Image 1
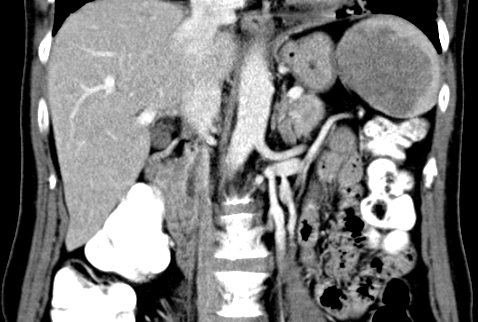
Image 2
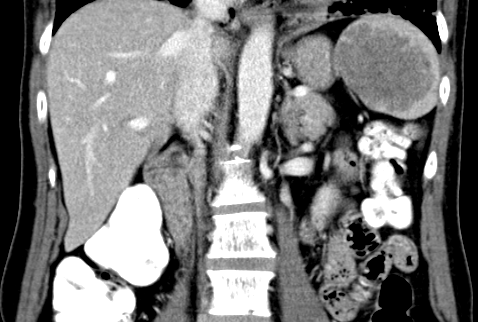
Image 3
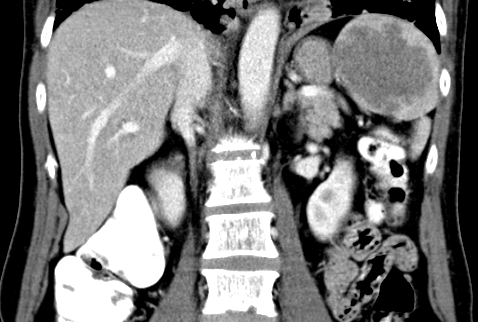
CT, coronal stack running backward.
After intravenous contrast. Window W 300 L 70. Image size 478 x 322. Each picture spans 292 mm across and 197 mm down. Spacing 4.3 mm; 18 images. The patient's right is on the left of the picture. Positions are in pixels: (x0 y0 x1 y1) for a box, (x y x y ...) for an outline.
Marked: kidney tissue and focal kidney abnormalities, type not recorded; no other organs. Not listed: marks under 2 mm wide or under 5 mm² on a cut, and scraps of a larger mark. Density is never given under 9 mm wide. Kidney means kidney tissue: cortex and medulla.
The left kidney comes into view on image 2. Right kidney: first seen on image 3. Image 2: left kidney (310 180 343 230).
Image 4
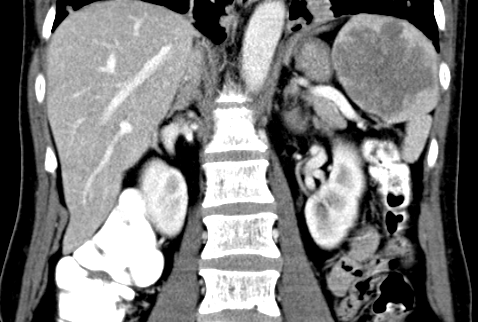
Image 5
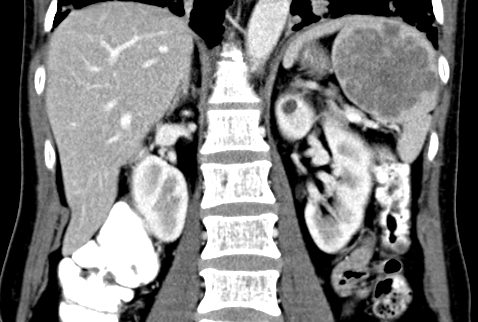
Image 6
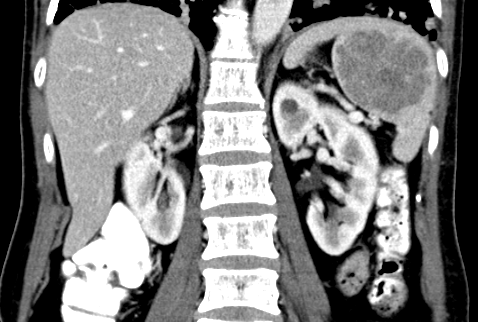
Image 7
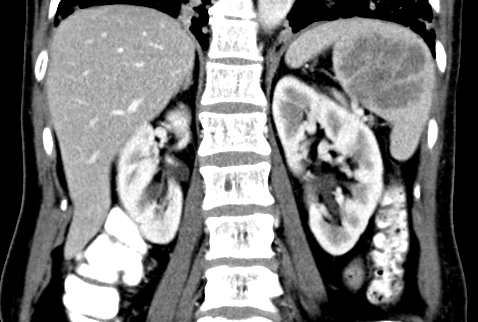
On image 5, right kidney (130 151 190 245). The left kidney has an abnormality of 12 x 9 mm, anteromedial upper third, seen from image 4 to 7; on image 6 it is at (279 97 300 115); attenuation near 25 HU, hypodense to the adjacent parenchyma (170 HU). The right kidney shows an abnormality that goes on past image 7.
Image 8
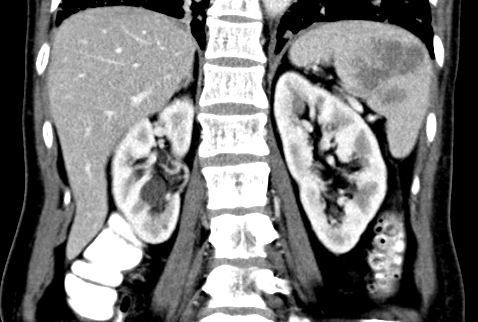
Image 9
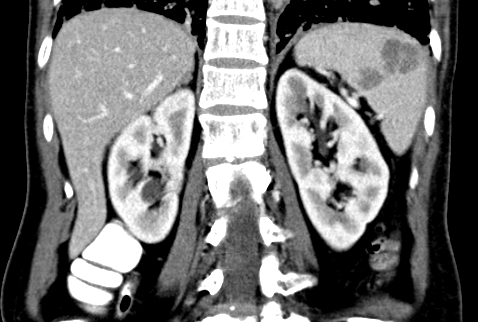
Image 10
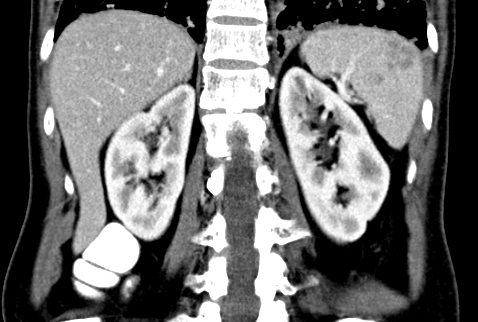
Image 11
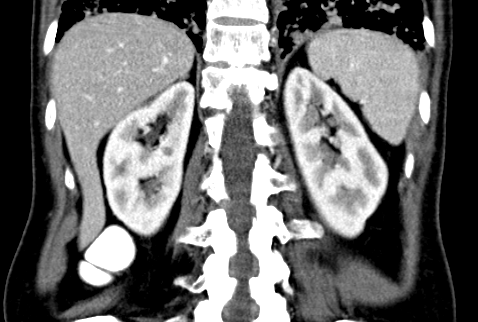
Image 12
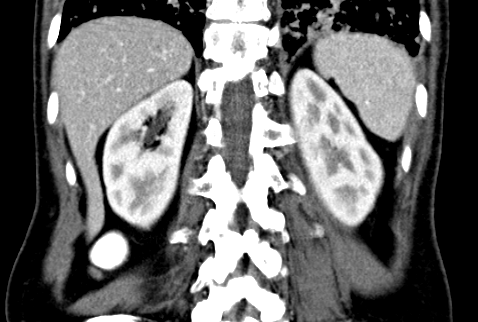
On image 11, right kidney (101 80 197 237) and left kidney (283 66 390 239). The right kidney has an abnormality of 18 x 13 mm, at the junction of the lower third and middle third, seen from image 7 to 10; on image 8 it is at (138 176 168 206); attenuation near 20 HU, near water density.
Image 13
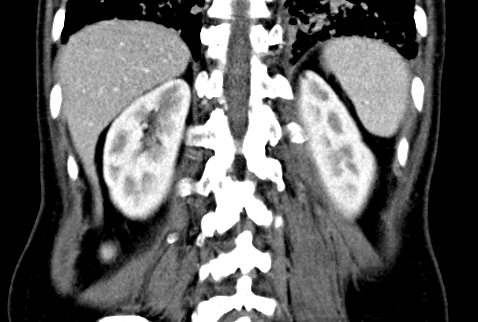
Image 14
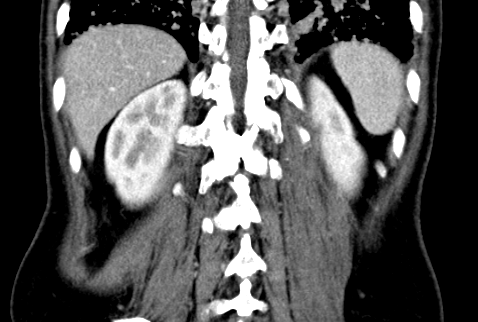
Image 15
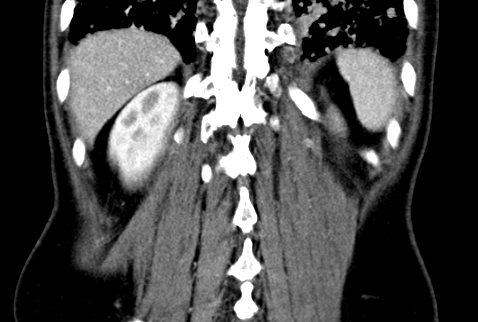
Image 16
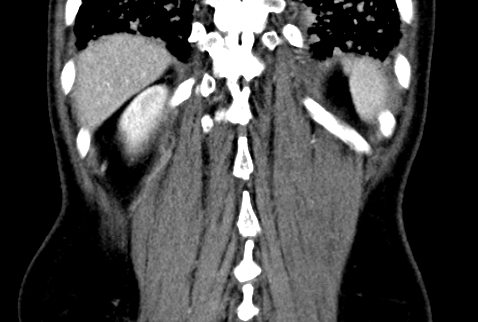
Image 16: right kidney (117 84 171 155). Left renal abnormality, seen on image 13, (301 73 308 80); under 5 mm on this cut. The left kidney ends on image 15.
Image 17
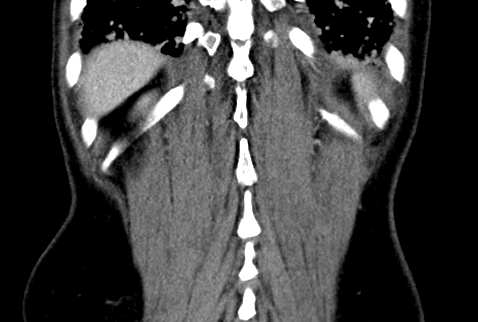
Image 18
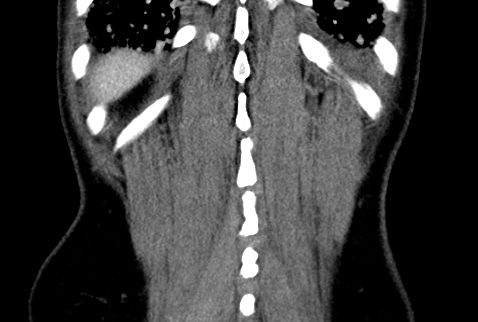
Images 17 to 18: no abnormality recorded. The right kidney ends on image 17.
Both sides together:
Right kidney: about 10.5 cm long, about 120 mL of kidney tissue, one marked abnormality.
The left kidney measures about 12 cm from pole to pole (tissue volume about 140 mL), with two marked abnormalities.